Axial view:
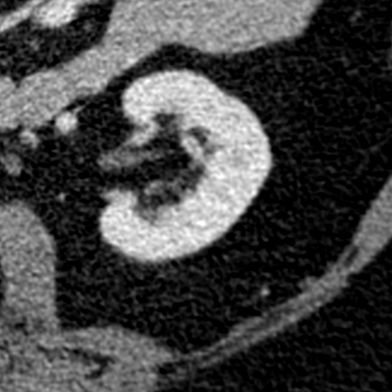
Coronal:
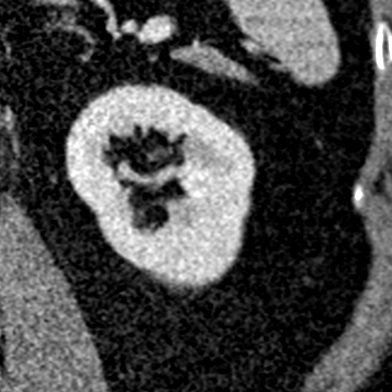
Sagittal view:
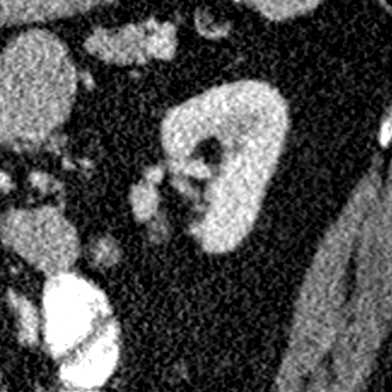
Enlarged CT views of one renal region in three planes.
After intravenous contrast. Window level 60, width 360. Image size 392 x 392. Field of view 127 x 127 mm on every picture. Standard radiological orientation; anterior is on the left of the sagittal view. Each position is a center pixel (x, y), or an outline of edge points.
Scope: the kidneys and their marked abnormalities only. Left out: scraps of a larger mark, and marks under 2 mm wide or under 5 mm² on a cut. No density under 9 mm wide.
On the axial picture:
Left kidney tissue: outline (173, 70) (183, 70) (207, 78) (215, 87) (220, 88) (233, 98) (241, 101) (244, 106) (251, 110) (257, 121) (261, 123) (266, 136) (266, 142) (271, 154) (271, 165) (264, 185) (257, 191) (252, 204) (244, 210) (242, 217) (236, 220) (233, 226) (219, 239) (205, 245) (200, 251) (183, 256) (170, 257) (165, 261) (139, 261) (125, 254) (119, 247) (115, 247) (102, 233) (101, 218) (103, 210) (108, 208) (114, 200) (118, 200) (124, 196) (133, 197) (136, 206) (149, 213) (154, 213) (170, 206) (182, 205) (192, 191) (198, 187) (203, 175) (204, 163) (209, 160) (213, 151) (213, 144) (207, 133) (184, 127) (172, 115) (156, 114) (152, 120) (141, 123) (127, 116) (124, 108) (124, 98) (127, 88) (132, 87) (137, 80), at the level of its middle third.
The left kidney shows no marked abnormality here.
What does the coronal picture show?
Left kidney tissue: outline (136, 89) (166, 89) (182, 94) (191, 103) (200, 106) (210, 112) (215, 118) (222, 120) (230, 126) (242, 137) (252, 155) (254, 179) (252, 191) (248, 198) (240, 247) (232, 263) (221, 276) (208, 284) (199, 286) (171, 284) (127, 261) (112, 247) (102, 231) (97, 215) (87, 202) (80, 197) (70, 181) (66, 161) (66, 148) (71, 128) (79, 116) (87, 109) (92, 100) (106, 93).
No abnormality is recorded in the left kidney on this cut.
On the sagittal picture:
Left kidney tissue: outline (240, 82) (262, 82) (273, 89) (284, 100) (287, 107) (287, 131) (283, 150) (278, 156) (273, 173) (266, 183) (261, 205) (251, 227) (242, 239) (230, 249) (220, 252) (210, 252) (205, 249) (200, 241) (199, 231) (200, 224) (208, 208) (208, 181) (211, 176) (217, 173) (223, 157) (222, 144) (218, 137) (214, 136) (200, 146) (194, 157) (182, 162) (169, 157) (165, 153) (162, 146) (162, 126) (167, 115) (177, 106) (184, 104) (202, 93) (227, 88).
No abnormality is recorded in the left kidney on this cut.